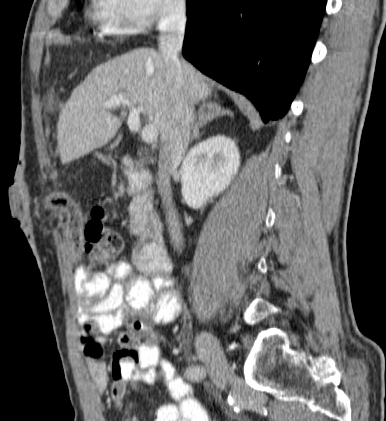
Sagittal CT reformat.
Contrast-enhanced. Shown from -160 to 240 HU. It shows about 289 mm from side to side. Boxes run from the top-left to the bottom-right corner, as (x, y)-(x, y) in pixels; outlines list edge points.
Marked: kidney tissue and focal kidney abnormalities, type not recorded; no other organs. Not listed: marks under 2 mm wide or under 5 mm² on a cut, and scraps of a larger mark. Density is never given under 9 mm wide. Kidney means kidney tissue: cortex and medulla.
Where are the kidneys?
Right kidney tissue: outline (214, 134) (224, 134) (229, 138) (232, 138) (236, 142) (236, 145) (240, 152) (240, 166) (227, 188) (223, 190) (216, 198) (213, 199) (207, 206) (201, 209) (194, 209) (184, 202) (183, 196) (181, 194) (180, 170) (188, 152) (194, 146) (210, 138).
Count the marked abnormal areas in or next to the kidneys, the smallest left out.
None.
No lesion is recorded in the right kidney on this cut.